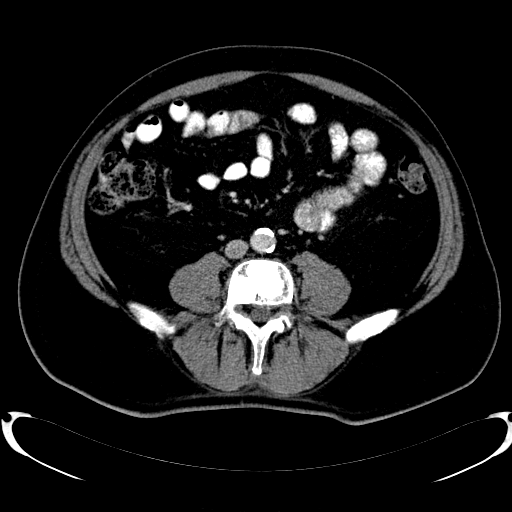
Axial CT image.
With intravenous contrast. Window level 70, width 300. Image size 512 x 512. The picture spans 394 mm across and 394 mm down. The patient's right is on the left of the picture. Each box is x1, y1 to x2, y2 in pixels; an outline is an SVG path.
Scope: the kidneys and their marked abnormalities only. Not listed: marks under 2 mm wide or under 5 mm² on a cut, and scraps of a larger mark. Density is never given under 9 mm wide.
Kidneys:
No kidney is on this slice, which lies less than 3 cm below the level of the kidneys.